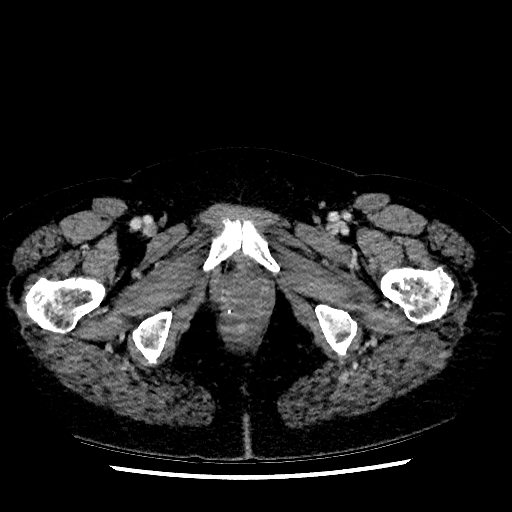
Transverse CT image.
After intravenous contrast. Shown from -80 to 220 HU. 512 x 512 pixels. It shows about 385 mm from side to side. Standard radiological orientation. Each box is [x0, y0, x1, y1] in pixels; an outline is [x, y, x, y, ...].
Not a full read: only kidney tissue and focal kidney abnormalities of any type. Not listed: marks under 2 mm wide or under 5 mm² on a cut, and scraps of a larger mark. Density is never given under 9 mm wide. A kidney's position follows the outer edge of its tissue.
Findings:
The slice lies below the level of the kidneys, by roughly 22 cm; no kidney tissue is cut.